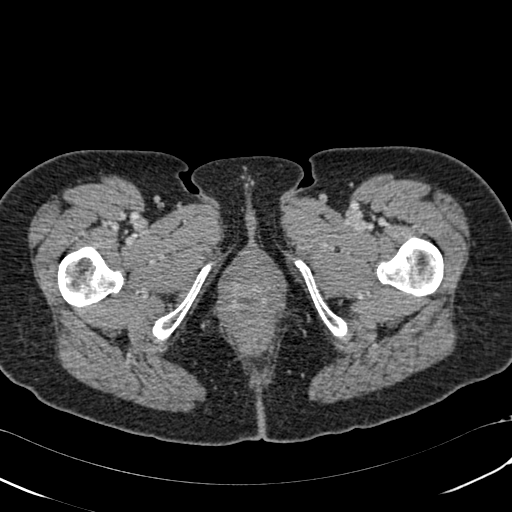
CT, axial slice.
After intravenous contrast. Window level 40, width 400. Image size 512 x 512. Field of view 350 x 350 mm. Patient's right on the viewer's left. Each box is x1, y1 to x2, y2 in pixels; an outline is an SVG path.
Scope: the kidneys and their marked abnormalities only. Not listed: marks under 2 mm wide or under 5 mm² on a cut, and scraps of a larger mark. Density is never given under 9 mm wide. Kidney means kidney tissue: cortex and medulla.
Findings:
The slice lies below the level of the kidneys, by about 21 cm; no kidney tissue is cut.